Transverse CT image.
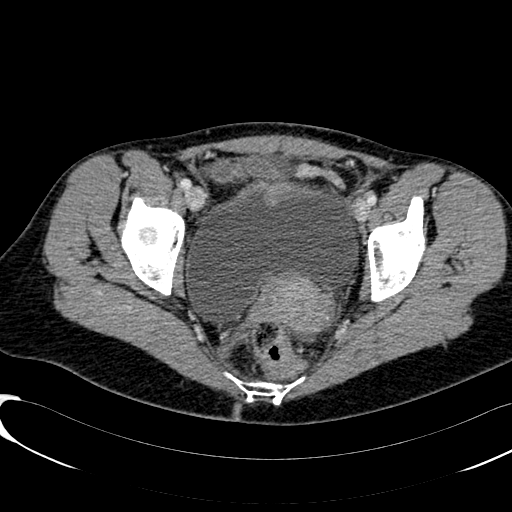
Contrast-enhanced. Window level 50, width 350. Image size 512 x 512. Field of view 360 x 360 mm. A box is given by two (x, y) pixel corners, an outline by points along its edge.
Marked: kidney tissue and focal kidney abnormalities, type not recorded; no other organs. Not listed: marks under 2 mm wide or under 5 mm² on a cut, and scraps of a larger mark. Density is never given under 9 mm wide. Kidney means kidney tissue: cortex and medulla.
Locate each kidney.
The slice lies below the level of the kidneys, by about 14 cm; no kidney tissue is cut.
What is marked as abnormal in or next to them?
None.